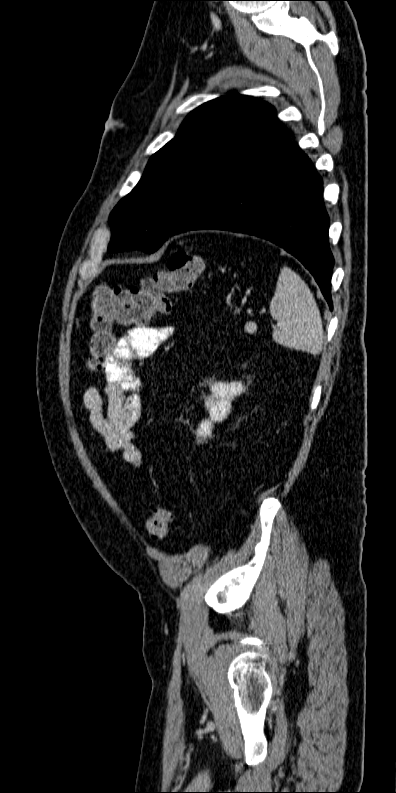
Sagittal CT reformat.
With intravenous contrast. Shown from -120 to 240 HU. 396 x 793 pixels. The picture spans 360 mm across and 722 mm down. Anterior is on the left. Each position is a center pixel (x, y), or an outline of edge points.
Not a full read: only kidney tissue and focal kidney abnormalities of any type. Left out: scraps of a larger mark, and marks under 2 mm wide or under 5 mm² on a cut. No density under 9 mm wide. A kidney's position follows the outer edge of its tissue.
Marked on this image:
Left kidney tissue: outline (213, 382) (228, 382) (230, 384) (233, 382) (240, 382) (244, 384) (244, 387) (243, 391) (240, 394) (232, 397) (232, 408) (230, 410) (230, 415) (223, 417) (219, 420) (213, 426) (214, 428) (211, 431) (212, 433) (202, 437) (198, 435) (199, 432) (197, 430) (208, 417) (205, 406) (207, 400) (214, 394) (214, 393) (210, 390) (209, 387) (209, 384).
No focal abnormality is marked in the left kidney on this image.